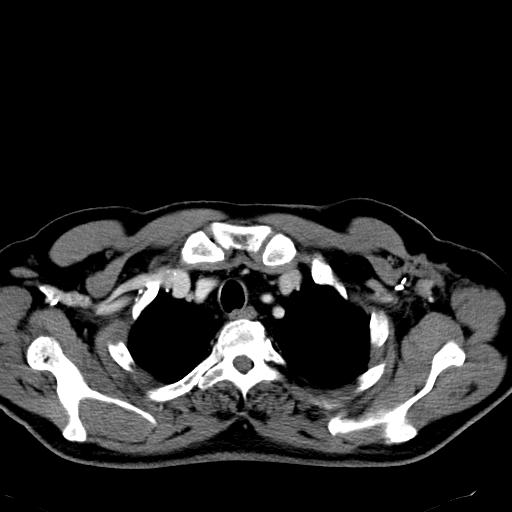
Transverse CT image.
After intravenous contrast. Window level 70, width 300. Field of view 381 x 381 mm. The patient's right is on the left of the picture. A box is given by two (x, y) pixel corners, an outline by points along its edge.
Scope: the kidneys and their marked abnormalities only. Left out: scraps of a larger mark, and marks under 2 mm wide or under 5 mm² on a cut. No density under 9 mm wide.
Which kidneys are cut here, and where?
This slice is roughly 23 cm above the level of the kidneys and shows no kidney.
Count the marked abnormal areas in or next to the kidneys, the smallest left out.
None.